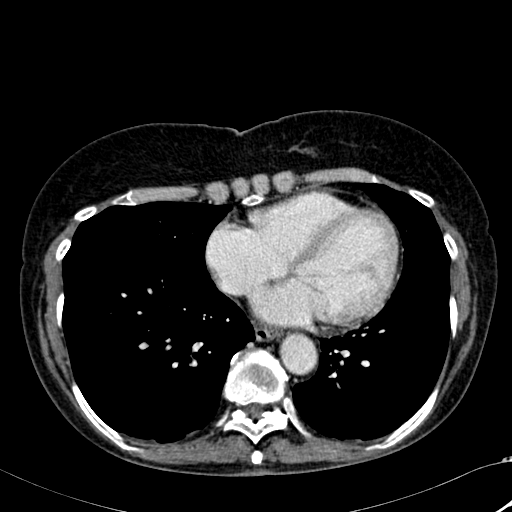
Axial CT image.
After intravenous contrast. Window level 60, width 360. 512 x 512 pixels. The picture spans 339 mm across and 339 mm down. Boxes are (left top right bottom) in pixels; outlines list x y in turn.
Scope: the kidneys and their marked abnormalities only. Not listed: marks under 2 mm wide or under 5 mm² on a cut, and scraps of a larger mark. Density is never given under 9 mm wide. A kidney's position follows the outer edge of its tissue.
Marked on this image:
No kidney is on this slice, which lies about 8 cm above the level of the kidney.